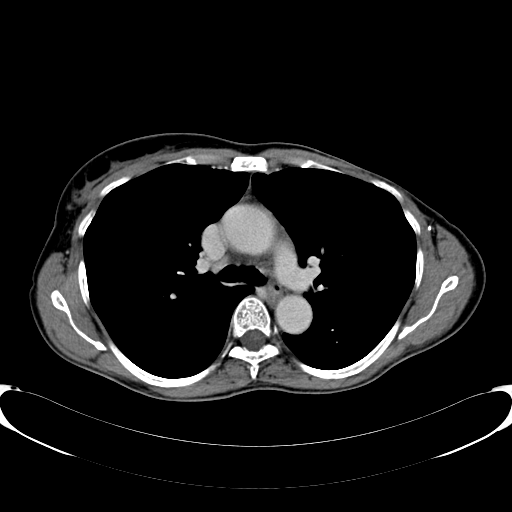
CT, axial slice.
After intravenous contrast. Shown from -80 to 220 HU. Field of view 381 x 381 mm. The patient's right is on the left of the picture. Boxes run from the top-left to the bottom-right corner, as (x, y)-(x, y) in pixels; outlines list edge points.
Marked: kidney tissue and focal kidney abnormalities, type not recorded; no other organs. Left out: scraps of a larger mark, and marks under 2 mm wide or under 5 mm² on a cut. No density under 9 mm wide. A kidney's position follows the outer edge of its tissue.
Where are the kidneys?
This slice is roughly 15 cm above the level of the kidneys and shows no kidney.
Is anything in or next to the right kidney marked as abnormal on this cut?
No.
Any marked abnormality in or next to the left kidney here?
No.